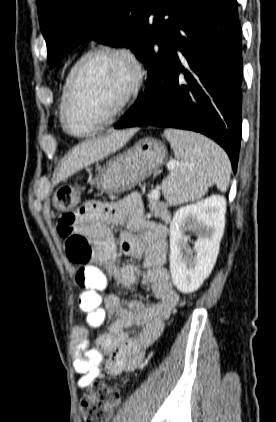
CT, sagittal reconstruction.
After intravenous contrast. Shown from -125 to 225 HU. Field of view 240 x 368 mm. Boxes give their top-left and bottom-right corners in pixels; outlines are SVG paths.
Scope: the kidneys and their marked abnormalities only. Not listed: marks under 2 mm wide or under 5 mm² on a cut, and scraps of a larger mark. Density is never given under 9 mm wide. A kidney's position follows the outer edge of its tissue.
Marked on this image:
The left renal parenchyma is at x1=167 y1=193 x2=229 y2=296.
No focal abnormality is marked in the left kidney on this image.